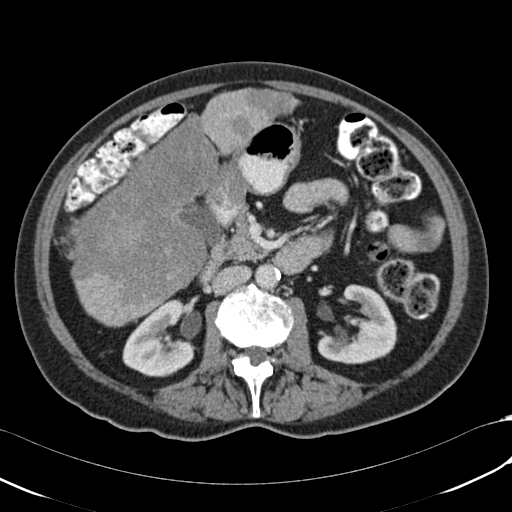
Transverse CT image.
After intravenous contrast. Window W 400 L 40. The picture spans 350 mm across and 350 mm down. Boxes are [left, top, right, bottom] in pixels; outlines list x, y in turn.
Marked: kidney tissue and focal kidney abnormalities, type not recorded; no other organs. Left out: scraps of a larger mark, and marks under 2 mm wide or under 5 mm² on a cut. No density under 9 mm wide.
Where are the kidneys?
The right renal parenchyma is at [120, 298, 196, 378], cut through its interpolar region. The left renal parenchyma is at [316, 283, 398, 365]; the slice crosses its interpolar region.
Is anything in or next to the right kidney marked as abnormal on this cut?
No. No focal abnormality is marked in the right kidney on this image.
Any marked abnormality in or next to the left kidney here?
No. No abnormality is recorded in the left kidney on this cut.